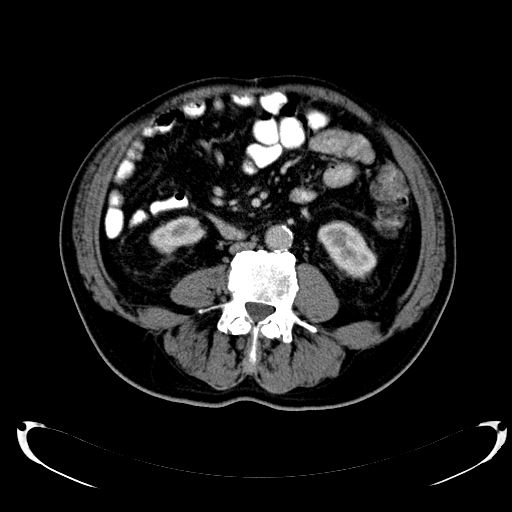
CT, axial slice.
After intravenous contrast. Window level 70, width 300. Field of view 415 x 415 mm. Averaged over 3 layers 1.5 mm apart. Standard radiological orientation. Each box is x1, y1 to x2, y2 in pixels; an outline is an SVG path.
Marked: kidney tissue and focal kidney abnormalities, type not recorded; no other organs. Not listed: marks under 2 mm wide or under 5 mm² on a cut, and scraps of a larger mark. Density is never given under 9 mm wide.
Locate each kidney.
Right kidney tissue: outline M188 217L195 218L200 224L198 225L200 229H203L202 236L197 241L192 244L180 246L172 251L163 250L152 242L153 233L164 222L170 221L172 219Z; the slice crosses its lower third. Left kidney tissue: outline M332 221L347 222L349 225L358 229L361 235L363 236L366 245L376 255V259L378 262L376 263L374 270L365 278H352L351 276L347 275L344 271L339 269L333 263L327 251L324 249L323 245L318 239V231L320 230V228Z, at the level of its lower third.
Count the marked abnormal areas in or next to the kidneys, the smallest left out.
None to list on this cut.